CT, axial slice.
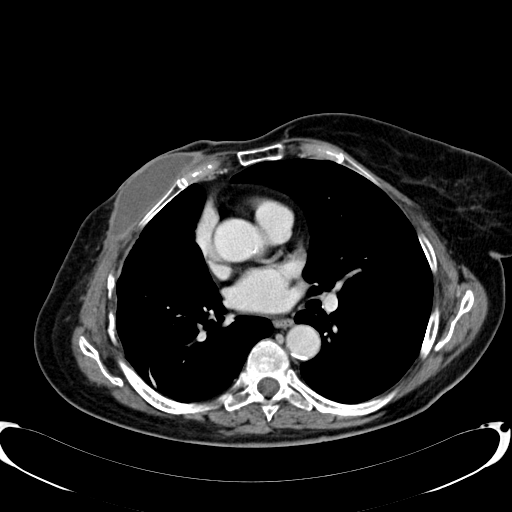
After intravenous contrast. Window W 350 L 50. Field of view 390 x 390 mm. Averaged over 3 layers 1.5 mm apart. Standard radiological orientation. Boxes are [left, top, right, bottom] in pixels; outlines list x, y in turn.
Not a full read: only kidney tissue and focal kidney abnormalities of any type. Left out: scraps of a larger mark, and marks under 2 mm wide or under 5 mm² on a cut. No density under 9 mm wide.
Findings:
This slice is roughly 14 cm above the level of the kidney and shows no kidney.